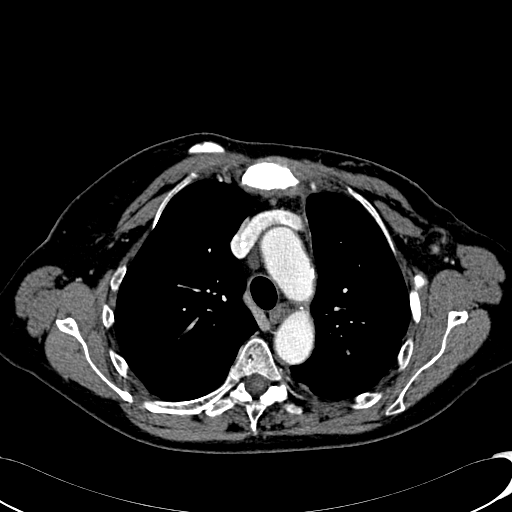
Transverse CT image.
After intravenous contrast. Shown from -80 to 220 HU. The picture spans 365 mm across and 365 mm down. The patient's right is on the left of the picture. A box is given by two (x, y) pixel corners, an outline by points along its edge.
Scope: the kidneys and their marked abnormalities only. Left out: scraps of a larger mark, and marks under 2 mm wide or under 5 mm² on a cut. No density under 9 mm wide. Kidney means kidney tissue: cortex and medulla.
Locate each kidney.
No kidney is on this slice, which lies roughly 16 cm above the level of the kidneys.
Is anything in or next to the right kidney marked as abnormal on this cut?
No.
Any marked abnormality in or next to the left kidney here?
No.